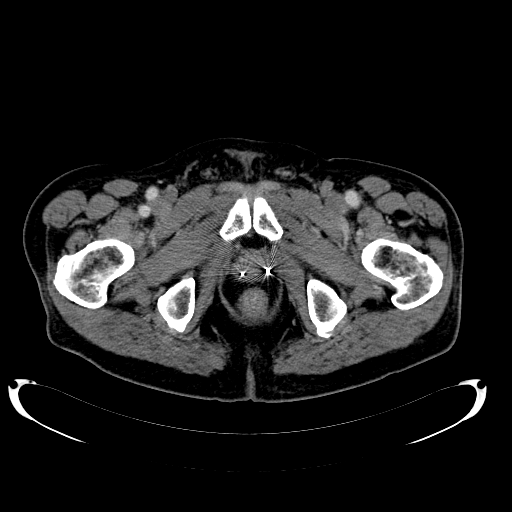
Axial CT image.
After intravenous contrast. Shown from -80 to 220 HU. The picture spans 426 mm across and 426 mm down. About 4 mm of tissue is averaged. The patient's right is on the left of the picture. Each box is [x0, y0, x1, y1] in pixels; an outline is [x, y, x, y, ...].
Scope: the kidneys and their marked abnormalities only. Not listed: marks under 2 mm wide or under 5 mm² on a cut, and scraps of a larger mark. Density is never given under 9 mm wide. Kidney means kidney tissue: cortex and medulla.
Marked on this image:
This slice is roughly 19 cm below the level of the kidneys and shows no kidney.